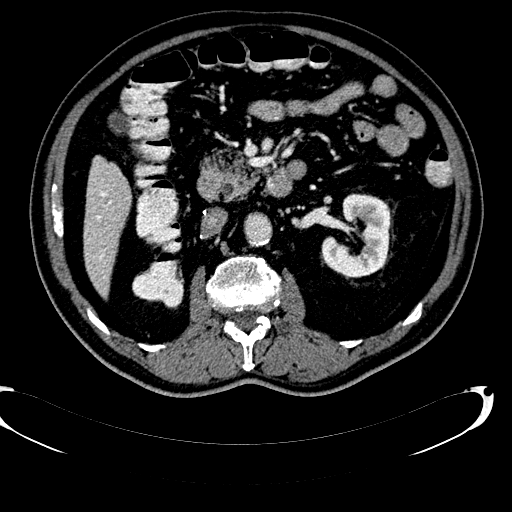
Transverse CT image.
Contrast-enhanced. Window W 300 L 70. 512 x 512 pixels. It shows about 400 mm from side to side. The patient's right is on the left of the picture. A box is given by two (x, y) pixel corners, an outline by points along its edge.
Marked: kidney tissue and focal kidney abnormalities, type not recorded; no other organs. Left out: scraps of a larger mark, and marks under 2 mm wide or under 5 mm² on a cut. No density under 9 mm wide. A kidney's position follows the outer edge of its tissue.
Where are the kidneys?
The right renal fossa holds no kidney. Left kidney (319, 193)-(392, 280), at the level of its middle third.
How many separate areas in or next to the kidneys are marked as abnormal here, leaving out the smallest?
None to list on this cut.